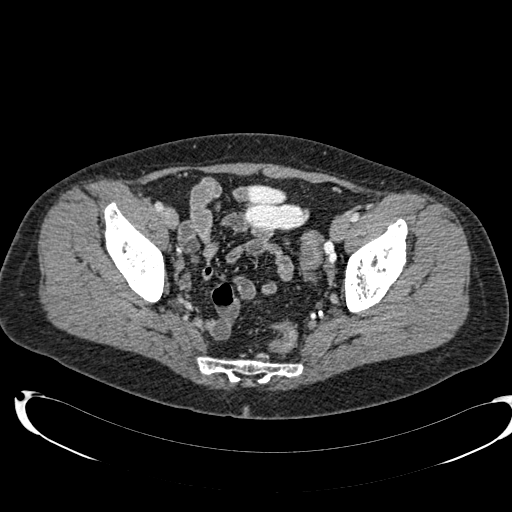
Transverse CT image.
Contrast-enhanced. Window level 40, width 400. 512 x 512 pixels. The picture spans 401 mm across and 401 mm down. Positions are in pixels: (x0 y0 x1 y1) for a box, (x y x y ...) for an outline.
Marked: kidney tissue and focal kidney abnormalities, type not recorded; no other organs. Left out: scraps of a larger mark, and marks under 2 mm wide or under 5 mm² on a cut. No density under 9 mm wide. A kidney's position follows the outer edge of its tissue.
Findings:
No kidney is on this slice, which lies roughly 9 cm below the level of the kidneys.